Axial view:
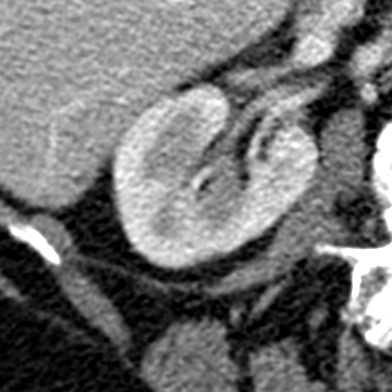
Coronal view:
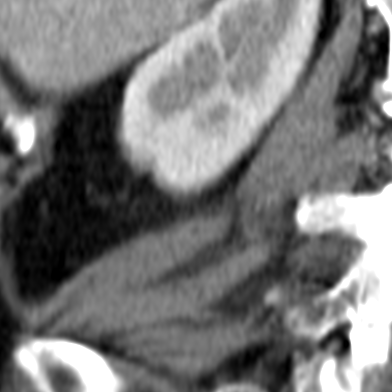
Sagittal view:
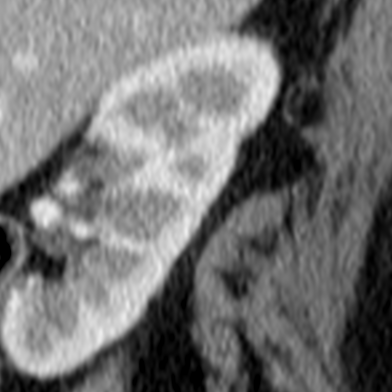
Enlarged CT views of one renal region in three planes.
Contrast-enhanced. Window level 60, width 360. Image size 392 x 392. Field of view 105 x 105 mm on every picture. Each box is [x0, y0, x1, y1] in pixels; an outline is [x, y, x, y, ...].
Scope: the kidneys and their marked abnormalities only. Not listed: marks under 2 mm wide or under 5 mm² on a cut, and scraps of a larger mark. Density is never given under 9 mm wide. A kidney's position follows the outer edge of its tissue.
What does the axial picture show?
The right renal parenchyma is at [112, 85, 322, 272].
No focal abnormality is marked in the right kidney on this image.
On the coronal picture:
Right kidney [115, 0, 324, 194] (partly outside the picture).
No abnormality is recorded in the right kidney on this cut.
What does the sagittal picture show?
The right renal parenchyma is at [0, 29, 282, 383].
No abnormality is recorded in the right kidney on this cut.